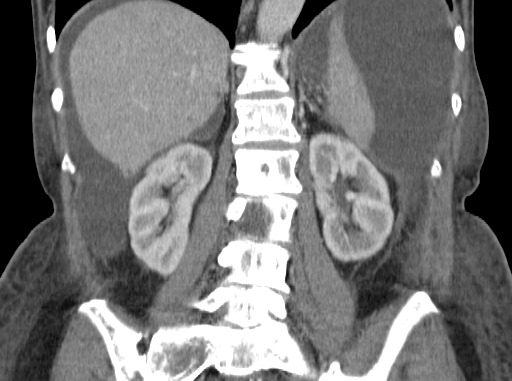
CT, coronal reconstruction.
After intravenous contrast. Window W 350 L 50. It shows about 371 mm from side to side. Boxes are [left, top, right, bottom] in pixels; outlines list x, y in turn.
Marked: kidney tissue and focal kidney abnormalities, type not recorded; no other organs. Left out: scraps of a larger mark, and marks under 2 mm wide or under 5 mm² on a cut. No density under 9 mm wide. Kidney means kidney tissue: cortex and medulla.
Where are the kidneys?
Right kidney tissue: [127, 140, 215, 278]. The left renal parenchyma is at [308, 133, 396, 264].
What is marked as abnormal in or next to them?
No lesion is recorded in either kidney on this cut.